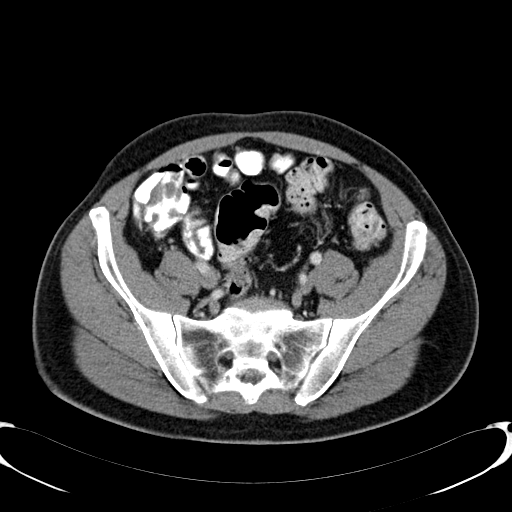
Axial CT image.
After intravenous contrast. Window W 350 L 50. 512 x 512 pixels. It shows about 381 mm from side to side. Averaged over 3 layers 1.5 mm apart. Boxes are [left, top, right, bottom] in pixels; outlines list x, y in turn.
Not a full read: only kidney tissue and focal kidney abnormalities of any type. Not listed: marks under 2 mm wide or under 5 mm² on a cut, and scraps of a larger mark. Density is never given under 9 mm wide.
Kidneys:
No kidney is on this slice, which lies roughly 11 cm below the level of the kidneys.